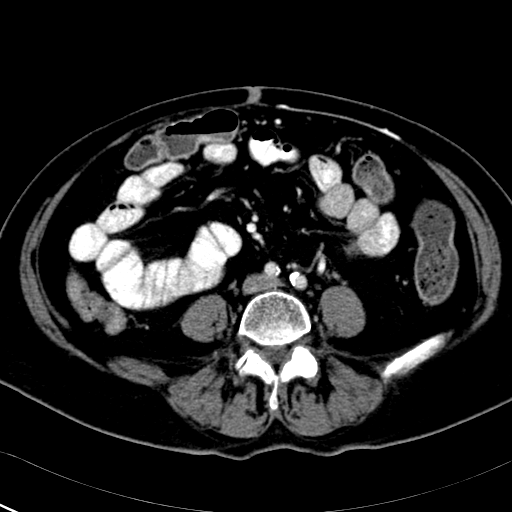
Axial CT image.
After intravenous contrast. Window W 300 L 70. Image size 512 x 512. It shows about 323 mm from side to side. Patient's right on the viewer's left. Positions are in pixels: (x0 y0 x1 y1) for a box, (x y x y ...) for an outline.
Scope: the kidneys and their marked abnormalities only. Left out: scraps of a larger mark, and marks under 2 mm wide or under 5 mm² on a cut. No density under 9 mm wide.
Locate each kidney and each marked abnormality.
No kidney is on this slice, which lies less than 3 cm below the level of the kidneys.